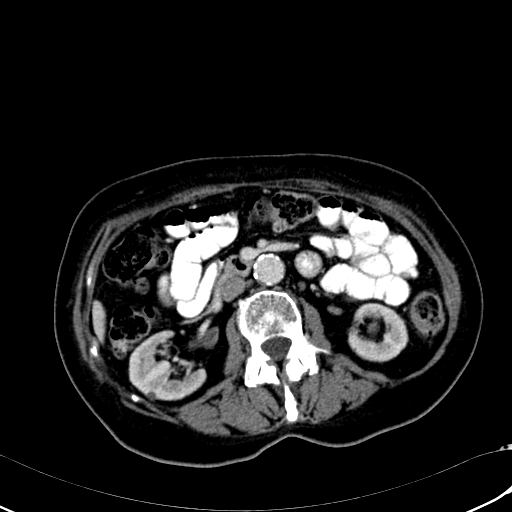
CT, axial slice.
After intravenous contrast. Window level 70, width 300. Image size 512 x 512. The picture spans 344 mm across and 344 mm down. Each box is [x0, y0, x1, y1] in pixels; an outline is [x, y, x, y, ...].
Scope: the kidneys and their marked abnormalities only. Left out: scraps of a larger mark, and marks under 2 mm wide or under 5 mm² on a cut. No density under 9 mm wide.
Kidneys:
Right kidney tissue: outline [163, 331, 173, 331, 174, 336, 161, 344, 158, 351, 157, 360, 165, 365, 166, 371, 170, 376, 176, 378, 182, 378, 200, 370, 204, 370, 206, 372, 206, 379, 197, 389, 189, 395, 178, 400, 156, 400, 156, 395, 151, 391, 145, 395, 130, 381, 129, 378, 129, 360, 132, 354, 148, 339], at the level of its mid portion. Left kidney tissue: outline [365, 304, 384, 305, 385, 307, 396, 311, 402, 317, 403, 322, 406, 326, 406, 331, 408, 332, 408, 342, 406, 343, 405, 348, 393, 359, 386, 360, 385, 362, 365, 359, 364, 357, 359, 356, 356, 353, 357, 350, 355, 348, 351, 348, 351, 346, 348, 344, 348, 333, 350, 332, 351, 327, 354, 325, 354, 316, 356, 315, 356, 311, 362, 305], cut through its lower pole.
6 x 6 mm lesion of the right kidney, posterior part, at [146, 390, 157, 402]. Lesion of the right kidney, at [172, 382, 178, 388]; only its edge is cut here.